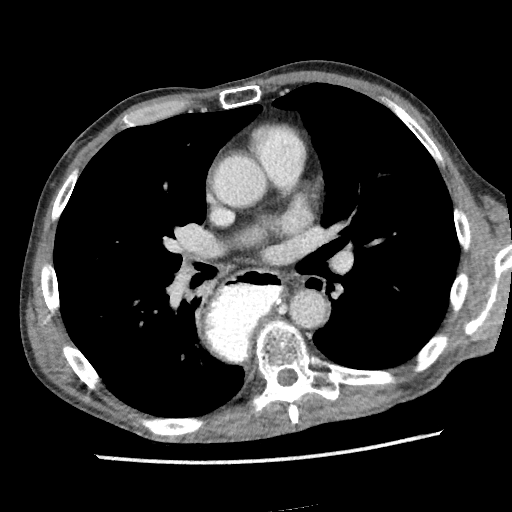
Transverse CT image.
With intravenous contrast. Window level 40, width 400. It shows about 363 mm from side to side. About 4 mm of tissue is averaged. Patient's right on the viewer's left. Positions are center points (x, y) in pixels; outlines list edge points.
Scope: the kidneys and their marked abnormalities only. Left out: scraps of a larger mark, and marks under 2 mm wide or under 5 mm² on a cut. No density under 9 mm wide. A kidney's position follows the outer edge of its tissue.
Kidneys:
This slice is about 9 cm above the level of the kidneys and shows no kidney.